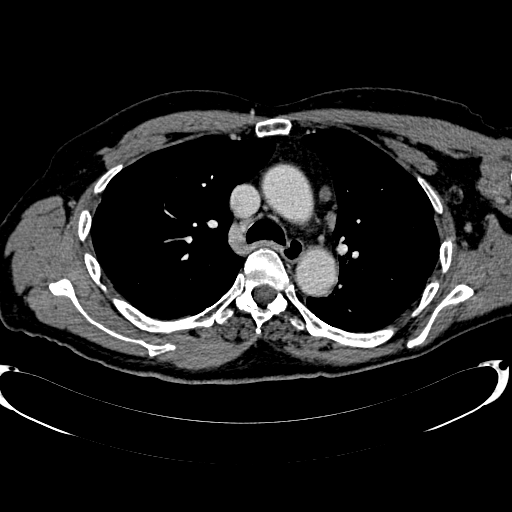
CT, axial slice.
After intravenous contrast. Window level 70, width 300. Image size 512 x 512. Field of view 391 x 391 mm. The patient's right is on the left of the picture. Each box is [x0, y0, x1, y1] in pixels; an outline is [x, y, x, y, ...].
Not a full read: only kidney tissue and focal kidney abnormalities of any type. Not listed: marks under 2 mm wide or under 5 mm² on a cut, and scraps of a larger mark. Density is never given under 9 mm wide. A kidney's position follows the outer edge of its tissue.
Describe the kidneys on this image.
This slice is about 20 cm above the level of the kidneys and shows no kidney.